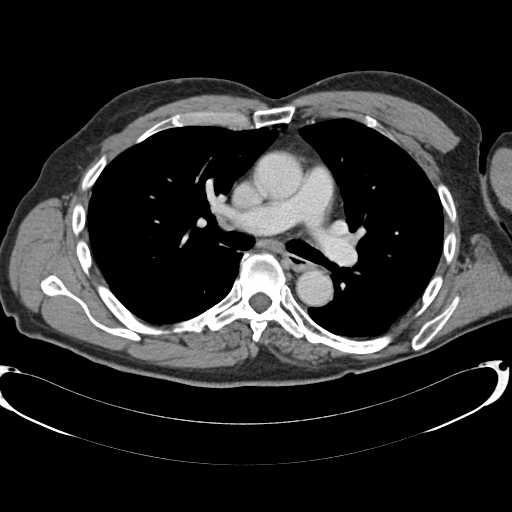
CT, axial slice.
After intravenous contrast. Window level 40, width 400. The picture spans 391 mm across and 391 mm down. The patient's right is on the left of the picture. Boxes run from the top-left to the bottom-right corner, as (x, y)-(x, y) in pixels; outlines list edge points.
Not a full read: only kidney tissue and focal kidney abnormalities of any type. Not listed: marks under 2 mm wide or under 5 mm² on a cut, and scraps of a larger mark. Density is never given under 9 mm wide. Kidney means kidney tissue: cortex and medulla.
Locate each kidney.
No kidney is on this slice, which lies roughly 17 cm above the level of the kidneys.
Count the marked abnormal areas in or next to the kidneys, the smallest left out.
None.